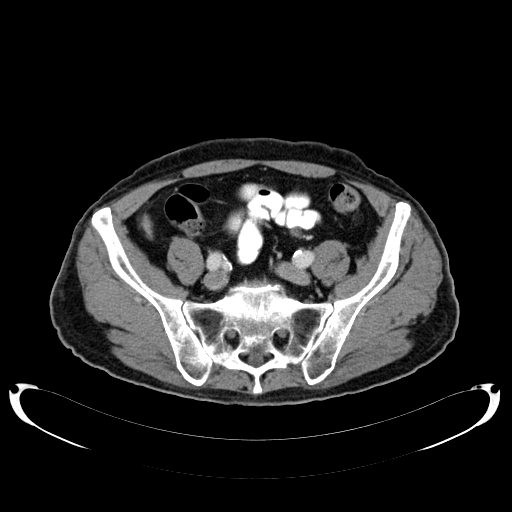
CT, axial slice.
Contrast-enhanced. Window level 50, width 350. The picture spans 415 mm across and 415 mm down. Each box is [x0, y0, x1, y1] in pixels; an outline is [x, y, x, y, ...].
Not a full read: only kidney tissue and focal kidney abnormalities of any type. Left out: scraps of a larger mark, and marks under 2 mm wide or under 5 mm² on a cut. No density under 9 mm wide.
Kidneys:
The slice lies below the level of the kidneys, by roughly 9 cm; no kidney tissue is cut.